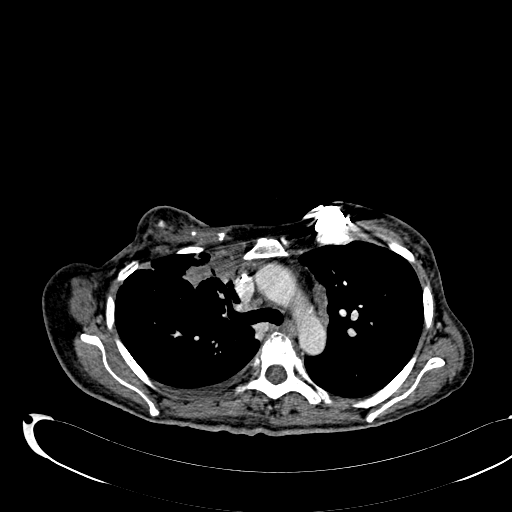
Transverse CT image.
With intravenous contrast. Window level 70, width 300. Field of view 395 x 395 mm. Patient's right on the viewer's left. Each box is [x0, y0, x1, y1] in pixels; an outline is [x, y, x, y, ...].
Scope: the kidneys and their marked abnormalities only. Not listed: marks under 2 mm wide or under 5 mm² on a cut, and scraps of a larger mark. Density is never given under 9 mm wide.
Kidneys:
The slice lies above the level of the kidneys, by about 14 cm; no kidney tissue is cut.